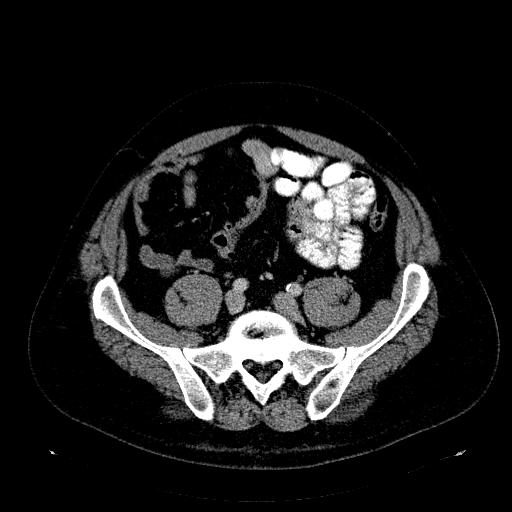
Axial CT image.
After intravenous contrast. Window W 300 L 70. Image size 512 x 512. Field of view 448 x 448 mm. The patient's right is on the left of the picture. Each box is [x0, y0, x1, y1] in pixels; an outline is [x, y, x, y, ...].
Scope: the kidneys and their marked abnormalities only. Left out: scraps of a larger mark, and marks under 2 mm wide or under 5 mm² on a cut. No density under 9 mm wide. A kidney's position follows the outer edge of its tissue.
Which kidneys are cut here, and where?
This slice is roughly 9 cm below the level of the kidneys and shows no kidney.
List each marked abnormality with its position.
None.